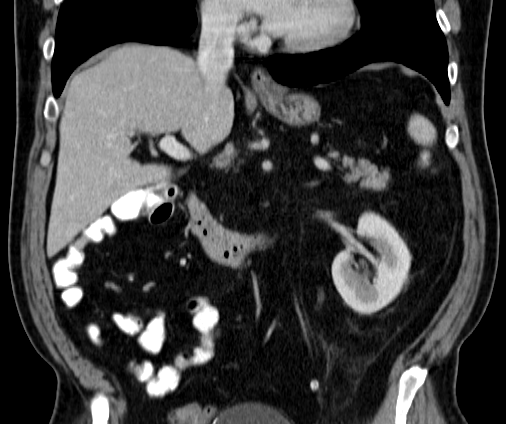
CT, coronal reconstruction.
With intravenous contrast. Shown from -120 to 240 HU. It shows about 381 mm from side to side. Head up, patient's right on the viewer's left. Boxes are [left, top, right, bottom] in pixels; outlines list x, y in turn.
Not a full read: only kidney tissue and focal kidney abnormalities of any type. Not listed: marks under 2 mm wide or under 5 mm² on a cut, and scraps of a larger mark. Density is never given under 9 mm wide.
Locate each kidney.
The right kidney is not seen on this cut. Left kidney tissue: outline [364, 213, 375, 213, 383, 217, 391, 224, 407, 245, 411, 257, 408, 279, 398, 296, 390, 304, 371, 315, 359, 314, 349, 307, 336, 288, 334, 278, 332, 276, 332, 265, 334, 263, 335, 257, 343, 250, 348, 250, 353, 256, 353, 267, 359, 272, 367, 271, 369, 275, 369, 282, 370, 284, 372, 282, 372, 277, 376, 270, 376, 265, 379, 261, 380, 255, 370, 241, 360, 237, 357, 233, 359, 219].
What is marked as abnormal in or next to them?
No focal abnormality is marked in the left kidney on this image.